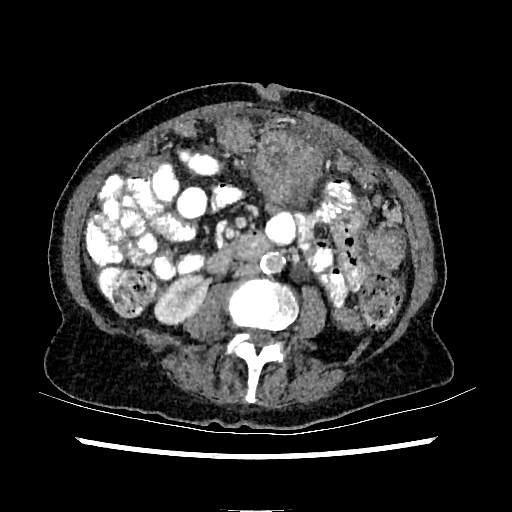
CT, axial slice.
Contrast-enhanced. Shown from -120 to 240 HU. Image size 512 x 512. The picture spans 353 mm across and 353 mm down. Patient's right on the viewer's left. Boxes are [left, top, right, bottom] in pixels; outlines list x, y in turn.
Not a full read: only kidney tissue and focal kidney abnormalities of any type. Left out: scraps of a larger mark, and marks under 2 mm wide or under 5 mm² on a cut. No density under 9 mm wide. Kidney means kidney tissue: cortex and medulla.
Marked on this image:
Right kidney tissue: [155, 275, 208, 326], cut through its lower pole. The left kidney is not seen on this cut.
No focal abnormality is marked in the right kidney on this image.